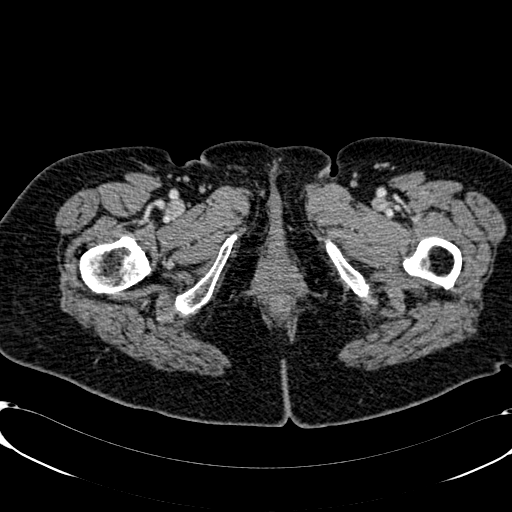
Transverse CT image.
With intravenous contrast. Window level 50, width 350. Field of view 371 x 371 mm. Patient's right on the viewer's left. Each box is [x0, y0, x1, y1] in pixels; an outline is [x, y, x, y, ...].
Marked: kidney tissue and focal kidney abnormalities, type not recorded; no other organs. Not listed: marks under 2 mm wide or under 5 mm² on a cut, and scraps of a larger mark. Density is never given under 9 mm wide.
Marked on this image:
This slice is about 22 cm below the level of the kidneys and shows no kidney.